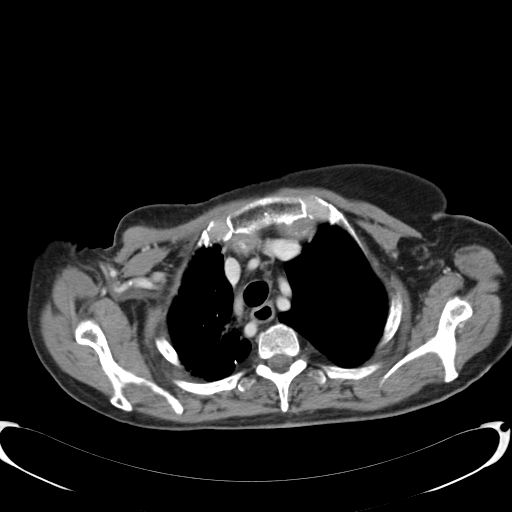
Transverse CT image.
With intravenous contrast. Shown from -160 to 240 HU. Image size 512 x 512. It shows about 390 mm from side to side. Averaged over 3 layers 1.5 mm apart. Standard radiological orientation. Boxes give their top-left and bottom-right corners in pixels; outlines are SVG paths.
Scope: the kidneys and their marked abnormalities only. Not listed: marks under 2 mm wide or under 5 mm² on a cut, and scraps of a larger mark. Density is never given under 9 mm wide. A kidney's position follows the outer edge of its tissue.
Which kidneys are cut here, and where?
The slice lies above the level of the kidney, by roughly 24 cm; no kidney tissue is cut.
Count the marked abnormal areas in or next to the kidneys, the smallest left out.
None.